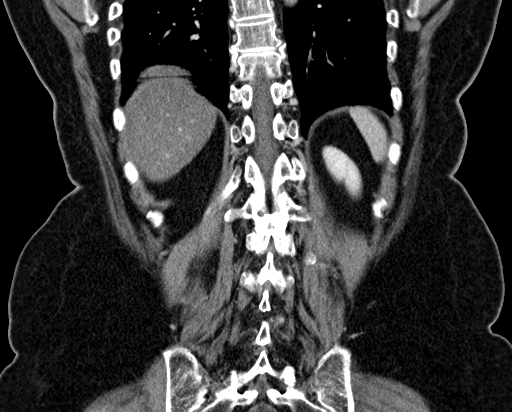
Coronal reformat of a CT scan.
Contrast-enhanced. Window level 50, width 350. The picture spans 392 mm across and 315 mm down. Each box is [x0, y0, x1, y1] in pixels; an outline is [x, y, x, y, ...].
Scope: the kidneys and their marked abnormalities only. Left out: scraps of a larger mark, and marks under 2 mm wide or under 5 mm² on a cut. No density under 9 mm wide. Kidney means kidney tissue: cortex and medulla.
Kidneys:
No right kidney on this image. Left kidney tissue: [321, 145, 362, 197].
No lesion is recorded in the left kidney on this cut.